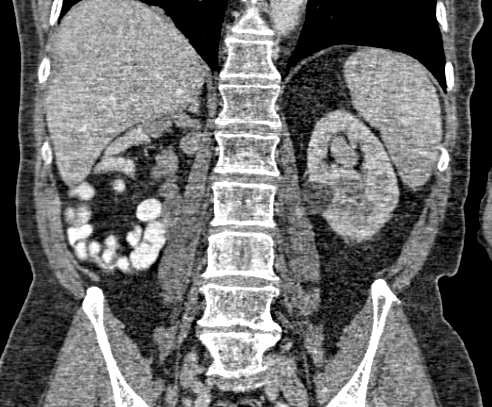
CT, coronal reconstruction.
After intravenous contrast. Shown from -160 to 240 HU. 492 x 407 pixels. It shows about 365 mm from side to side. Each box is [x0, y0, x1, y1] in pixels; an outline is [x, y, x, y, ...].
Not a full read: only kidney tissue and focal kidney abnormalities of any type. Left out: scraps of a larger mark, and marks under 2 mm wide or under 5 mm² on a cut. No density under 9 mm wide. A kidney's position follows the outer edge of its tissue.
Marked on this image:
No right kidney on this image. Left kidney tissue: outline [339, 109, 356, 117, 370, 130, 379, 141, 391, 162, 397, 180, 398, 204, 392, 213, 390, 219, 374, 237, 367, 241, 351, 241, 347, 238, 340, 236, 325, 219, 324, 215, 320, 213, 321, 210, 326, 210, 329, 207, 333, 196, 332, 192, 326, 184, 316, 181, 306, 182, 306, 179, 310, 177, 309, 163, 307, 161, 307, 156, 316, 124, 330, 112].
26 by 24 mm lesion of the left kidney, medial part, at [297, 180, 334, 214]; average density -20 HU, lower than the kidney tissue beside it (about 85 HU).